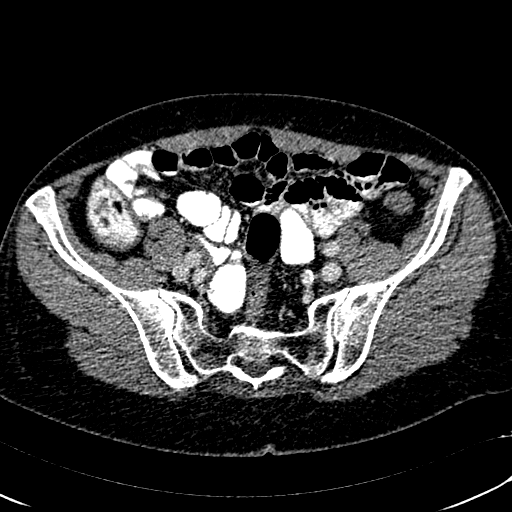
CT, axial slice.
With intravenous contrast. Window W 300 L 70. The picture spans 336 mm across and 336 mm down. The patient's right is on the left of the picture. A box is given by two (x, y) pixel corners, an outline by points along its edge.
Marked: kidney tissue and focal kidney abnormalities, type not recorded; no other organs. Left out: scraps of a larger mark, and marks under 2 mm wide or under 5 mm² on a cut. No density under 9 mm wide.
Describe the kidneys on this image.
The slice lies below the level of the kidneys, by roughly 8 cm; no kidney tissue is cut.